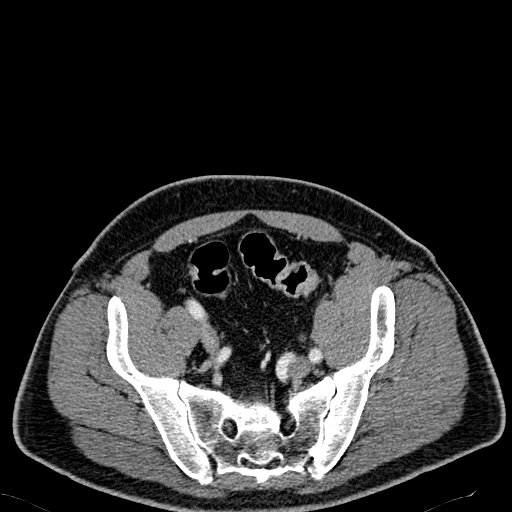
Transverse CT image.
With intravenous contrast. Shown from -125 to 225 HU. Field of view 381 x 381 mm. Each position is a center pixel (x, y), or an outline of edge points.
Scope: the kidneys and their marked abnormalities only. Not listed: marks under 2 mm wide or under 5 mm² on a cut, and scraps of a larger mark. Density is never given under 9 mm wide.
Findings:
The slice lies below the level of the kidneys, by roughly 12 cm; no kidney tissue is cut.